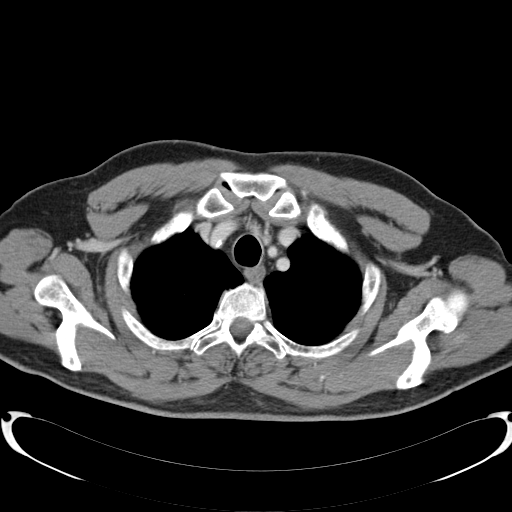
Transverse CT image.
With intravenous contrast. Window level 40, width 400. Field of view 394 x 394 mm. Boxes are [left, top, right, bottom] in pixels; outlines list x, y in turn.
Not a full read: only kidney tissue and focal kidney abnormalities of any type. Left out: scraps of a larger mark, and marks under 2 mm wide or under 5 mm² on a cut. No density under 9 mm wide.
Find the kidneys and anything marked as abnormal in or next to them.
No kidney is on this slice, which lies roughly 23 cm above the level of the kidneys.